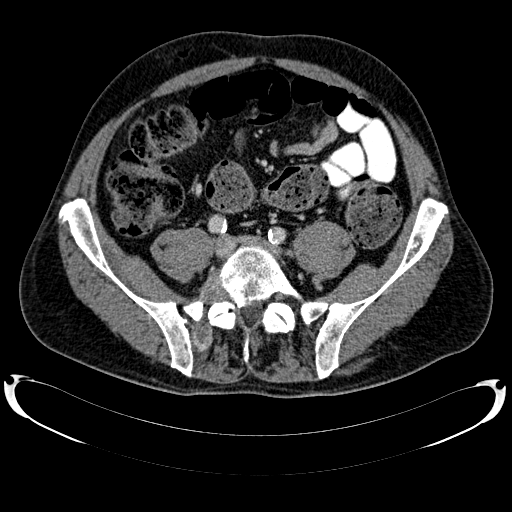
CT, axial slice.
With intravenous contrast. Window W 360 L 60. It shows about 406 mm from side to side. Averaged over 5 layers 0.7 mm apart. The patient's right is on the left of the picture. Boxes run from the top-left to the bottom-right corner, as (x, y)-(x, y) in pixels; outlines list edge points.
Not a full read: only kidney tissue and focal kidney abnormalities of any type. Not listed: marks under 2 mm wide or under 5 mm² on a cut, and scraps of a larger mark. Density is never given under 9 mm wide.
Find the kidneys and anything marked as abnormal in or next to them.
This slice is about 6 cm below the level of the kidneys and shows no kidney.